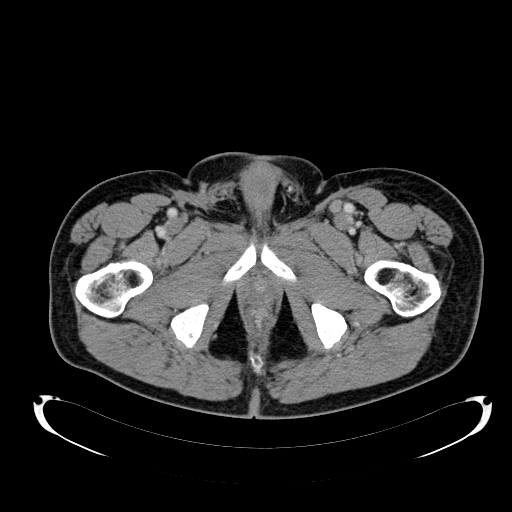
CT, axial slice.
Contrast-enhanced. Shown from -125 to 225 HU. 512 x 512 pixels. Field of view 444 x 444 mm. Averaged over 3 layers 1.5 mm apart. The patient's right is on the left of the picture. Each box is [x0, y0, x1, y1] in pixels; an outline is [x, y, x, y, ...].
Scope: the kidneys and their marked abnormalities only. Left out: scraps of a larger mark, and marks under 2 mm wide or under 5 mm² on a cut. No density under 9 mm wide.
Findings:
This slice is roughly 21 cm below the level of the kidneys and shows no kidney.